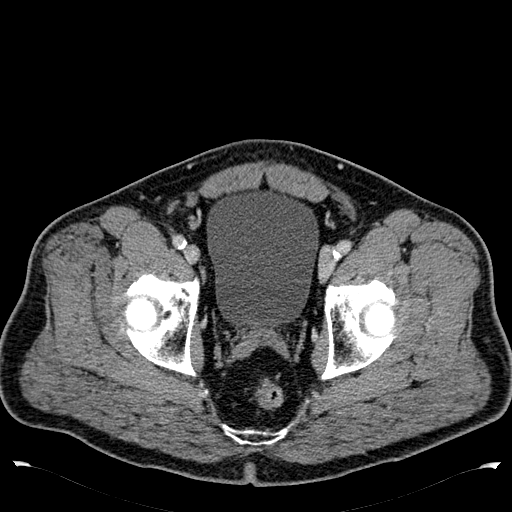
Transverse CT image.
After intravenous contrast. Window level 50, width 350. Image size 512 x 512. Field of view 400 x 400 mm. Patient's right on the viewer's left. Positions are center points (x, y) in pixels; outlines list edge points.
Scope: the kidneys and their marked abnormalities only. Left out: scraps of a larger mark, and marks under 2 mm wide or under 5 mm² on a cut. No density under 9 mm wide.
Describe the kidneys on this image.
The slice lies below the level of the kidneys, by about 16 cm; no kidney tissue is cut.